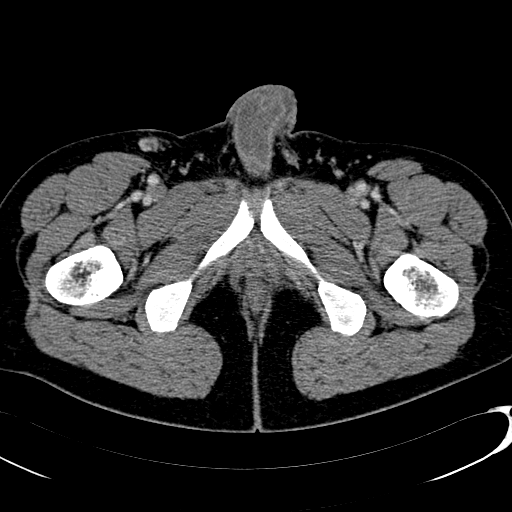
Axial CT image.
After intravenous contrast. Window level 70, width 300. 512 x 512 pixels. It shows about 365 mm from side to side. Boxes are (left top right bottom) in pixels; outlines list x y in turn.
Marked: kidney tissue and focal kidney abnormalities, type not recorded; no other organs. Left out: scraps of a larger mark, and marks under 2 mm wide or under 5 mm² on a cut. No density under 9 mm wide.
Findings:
This slice is roughly 24 cm below the level of the kidneys and shows no kidney.